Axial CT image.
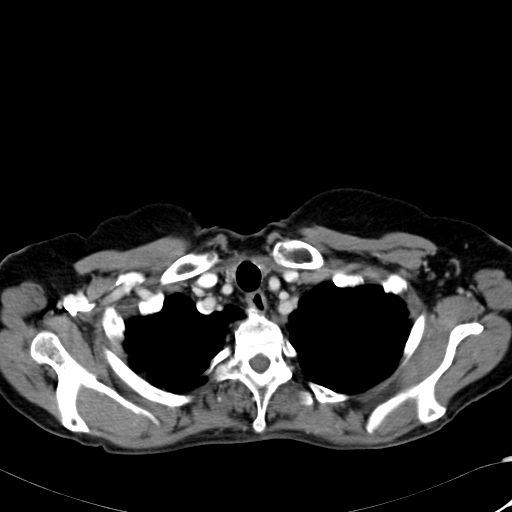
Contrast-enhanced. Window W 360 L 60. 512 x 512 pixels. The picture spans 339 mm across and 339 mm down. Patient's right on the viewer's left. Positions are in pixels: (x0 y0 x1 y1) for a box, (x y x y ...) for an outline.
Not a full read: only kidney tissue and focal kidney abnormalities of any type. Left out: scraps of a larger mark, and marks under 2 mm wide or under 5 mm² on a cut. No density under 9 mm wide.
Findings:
The slice lies above the level of the kidney, by roughly 25 cm; no kidney tissue is cut.